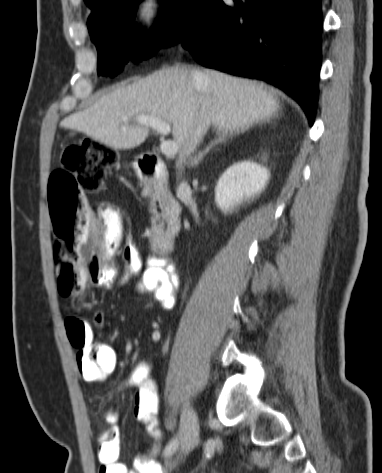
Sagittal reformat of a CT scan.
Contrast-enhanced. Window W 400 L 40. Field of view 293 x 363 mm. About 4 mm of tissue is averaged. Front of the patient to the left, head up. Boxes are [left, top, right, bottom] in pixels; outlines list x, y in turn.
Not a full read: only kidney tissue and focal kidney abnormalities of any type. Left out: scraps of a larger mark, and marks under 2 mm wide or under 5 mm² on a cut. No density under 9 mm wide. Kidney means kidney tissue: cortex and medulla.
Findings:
Right kidney tissue: outline [243, 160, 253, 160, 263, 164, 269, 171, 269, 178, 265, 187, 259, 194, 241, 204, 235, 211, 230, 213, 223, 213, 217, 205, 216, 200, 218, 181, 222, 174, 228, 168].
No focal abnormality is marked in the right kidney on this image.